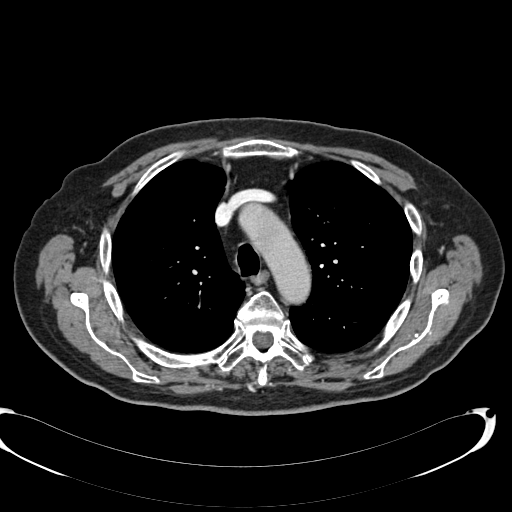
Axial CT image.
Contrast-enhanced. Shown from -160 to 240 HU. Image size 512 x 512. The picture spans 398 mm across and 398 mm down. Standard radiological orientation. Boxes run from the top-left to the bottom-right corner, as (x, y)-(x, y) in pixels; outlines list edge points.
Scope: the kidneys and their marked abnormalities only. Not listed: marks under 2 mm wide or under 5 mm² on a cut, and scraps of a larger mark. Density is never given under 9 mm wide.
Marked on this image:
The slice lies above the level of the kidneys, by roughly 19 cm; no kidney tissue is cut.